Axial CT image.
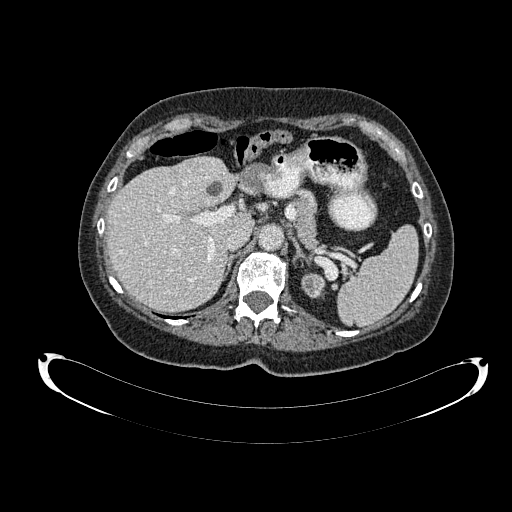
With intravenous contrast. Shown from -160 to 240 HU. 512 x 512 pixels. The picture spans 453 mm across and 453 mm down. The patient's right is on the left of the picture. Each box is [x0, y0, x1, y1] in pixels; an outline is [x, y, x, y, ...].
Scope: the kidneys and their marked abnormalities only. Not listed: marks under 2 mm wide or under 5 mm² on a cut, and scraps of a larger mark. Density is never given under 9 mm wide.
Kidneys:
No right kidney on this image. Left kidney [300, 273, 326, 299], at the level of its upper third.
No abnormality is recorded in the left kidney on this cut.